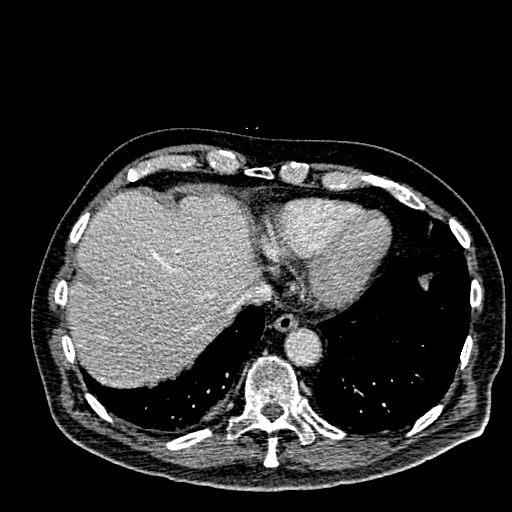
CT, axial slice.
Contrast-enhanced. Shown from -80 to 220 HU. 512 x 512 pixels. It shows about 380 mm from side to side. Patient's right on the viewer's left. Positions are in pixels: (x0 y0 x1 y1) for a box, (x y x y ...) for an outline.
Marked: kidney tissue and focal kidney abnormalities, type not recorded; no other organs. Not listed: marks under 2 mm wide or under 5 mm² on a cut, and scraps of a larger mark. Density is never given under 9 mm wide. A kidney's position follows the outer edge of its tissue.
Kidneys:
No kidney is on this slice, which lies roughly 6 cm above the level of the kidney.